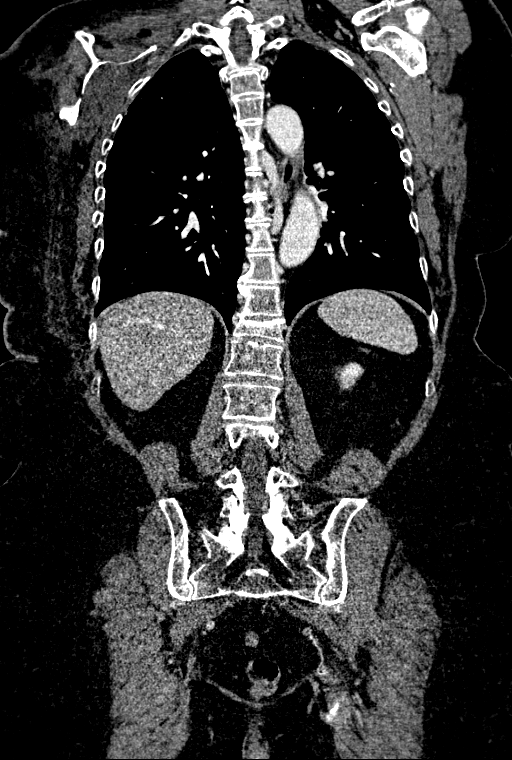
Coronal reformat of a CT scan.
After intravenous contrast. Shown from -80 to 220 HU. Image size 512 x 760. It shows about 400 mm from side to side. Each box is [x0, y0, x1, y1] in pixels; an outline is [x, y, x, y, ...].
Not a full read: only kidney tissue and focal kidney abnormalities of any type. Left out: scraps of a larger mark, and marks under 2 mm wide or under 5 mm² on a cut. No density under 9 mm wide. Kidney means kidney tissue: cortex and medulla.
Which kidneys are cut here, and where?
The right kidney is not seen on this cut. Left kidney [338, 361, 363, 389].
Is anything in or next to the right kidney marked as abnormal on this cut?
No.
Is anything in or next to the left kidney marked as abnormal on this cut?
No. The left kidney shows no marked abnormality here.